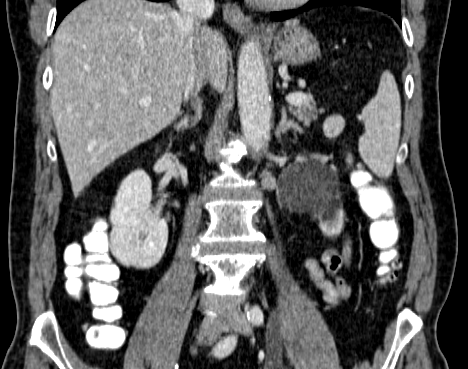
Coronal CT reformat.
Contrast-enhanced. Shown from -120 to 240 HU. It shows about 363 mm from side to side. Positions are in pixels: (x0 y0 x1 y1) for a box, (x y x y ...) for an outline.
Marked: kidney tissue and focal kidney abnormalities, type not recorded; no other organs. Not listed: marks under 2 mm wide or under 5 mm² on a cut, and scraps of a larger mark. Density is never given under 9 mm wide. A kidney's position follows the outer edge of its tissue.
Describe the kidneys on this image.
Right kidney tissue: outline (138 170 145 172 151 182 151 197 146 207 153 211 160 219 166 221 168 230 167 244 164 253 159 261 150 267 144 268 134 267 132 265 128 265 124 267 113 255 110 242 110 232 113 229 111 213 117 194 125 178 131 172 136 172). Left kidney tissue: outline (339 209 342 210 342 214 345 219 343 228 337 238 327 238 322 234 322 231 320 228 320 221 332 221 334 220).
No lesion is recorded in either kidney on this cut.